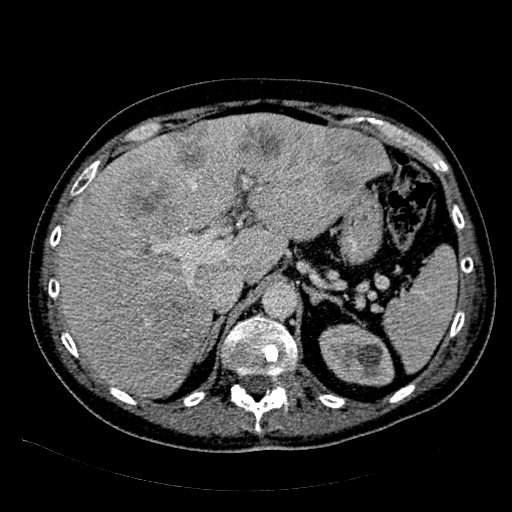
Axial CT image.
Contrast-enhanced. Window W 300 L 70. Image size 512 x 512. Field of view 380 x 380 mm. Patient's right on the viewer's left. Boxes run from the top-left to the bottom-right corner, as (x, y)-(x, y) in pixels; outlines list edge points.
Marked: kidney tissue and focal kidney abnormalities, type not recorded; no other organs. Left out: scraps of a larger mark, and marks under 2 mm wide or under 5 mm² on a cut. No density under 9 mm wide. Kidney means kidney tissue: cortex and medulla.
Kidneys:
The right kidney is not seen on this cut. Left kidney (318, 323)-(396, 388), cut through its upper pole.
The left kidney has an abnormality of 2.2 x 2.0 cm, lateral part, at (355, 343)-(384, 374); attenuation near 10 HU, close to water in density.